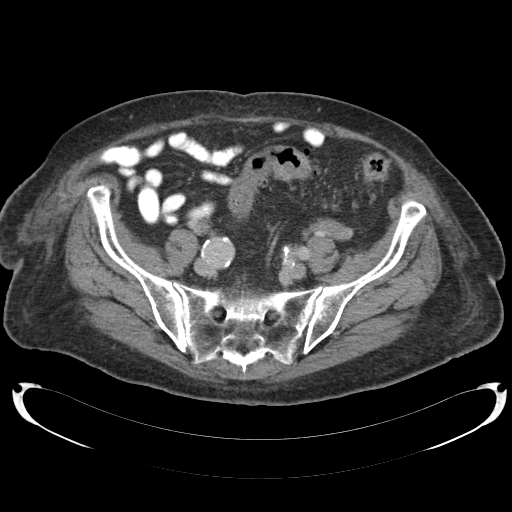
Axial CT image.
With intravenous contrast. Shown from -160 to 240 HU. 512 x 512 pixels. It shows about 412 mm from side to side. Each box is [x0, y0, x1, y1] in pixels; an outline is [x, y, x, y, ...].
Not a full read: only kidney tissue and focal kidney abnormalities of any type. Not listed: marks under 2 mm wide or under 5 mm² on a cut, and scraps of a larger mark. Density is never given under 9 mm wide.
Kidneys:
The slice lies below the level of the kidneys, by roughly 8 cm; no kidney tissue is cut.